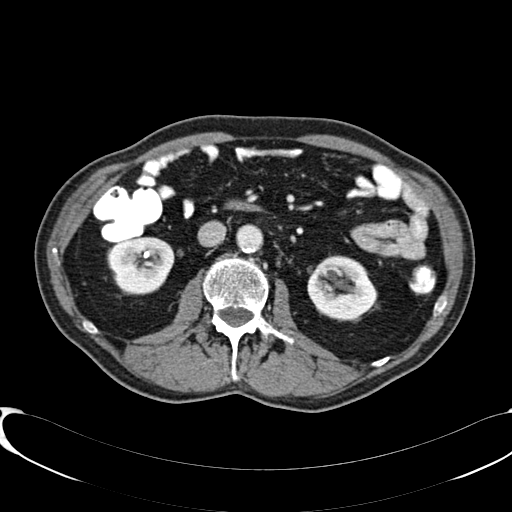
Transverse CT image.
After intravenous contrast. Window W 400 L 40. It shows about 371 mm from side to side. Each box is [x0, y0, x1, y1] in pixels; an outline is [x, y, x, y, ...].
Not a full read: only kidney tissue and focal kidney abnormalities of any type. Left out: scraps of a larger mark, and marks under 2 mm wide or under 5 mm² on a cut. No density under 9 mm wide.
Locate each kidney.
The right renal parenchyma is at [107, 235, 176, 296], at the level of its lower pole. Left kidney [305, 255, 379, 322].
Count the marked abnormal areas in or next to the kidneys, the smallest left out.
None.
No focal abnormality is recorded in either kidney on this cut.